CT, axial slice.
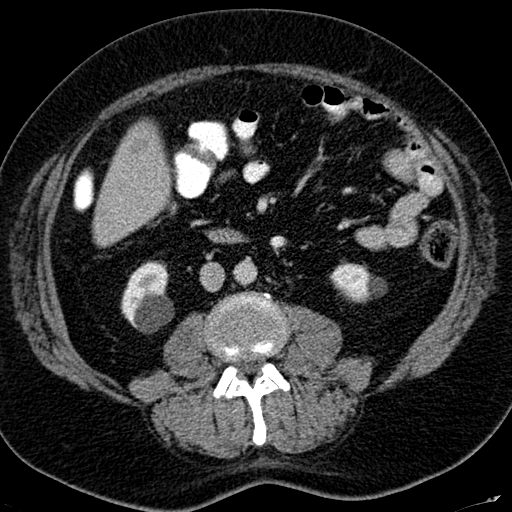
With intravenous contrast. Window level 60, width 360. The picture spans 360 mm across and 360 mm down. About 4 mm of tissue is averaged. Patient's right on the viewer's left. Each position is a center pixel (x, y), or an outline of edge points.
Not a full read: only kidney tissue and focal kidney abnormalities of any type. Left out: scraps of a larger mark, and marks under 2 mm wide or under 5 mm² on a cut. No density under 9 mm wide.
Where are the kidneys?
Right kidney tissue: outline (148, 263) (158, 263) (163, 266) (167, 274) (165, 293) (160, 295) (147, 294) (140, 302) (135, 312) (133, 322) (123, 311) (123, 296) (128, 288) (129, 280) (132, 275) (140, 267); the slice crosses its lower pole. Left kidney tissue: outline (347, 264) (357, 265) (361, 267) (370, 276) (369, 279) (370, 282) (367, 285) (368, 291) (367, 292) (370, 298) (363, 300) (353, 300) (335, 284) (333, 281) (333, 274) (335, 270); the slice crosses its lower pole.
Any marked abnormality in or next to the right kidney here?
Yes. 32 by 25 mm lesion of the right kidney, posterior part, at center (154, 314); about 10 HU inside, near water density.
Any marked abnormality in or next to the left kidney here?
Yes. The left kidney has a lesion of 15 by 14 mm, lateral part, at center (377, 287); about 10 HU inside, close to water in density, lower than the kidney tissue beside it (about 155 HU).